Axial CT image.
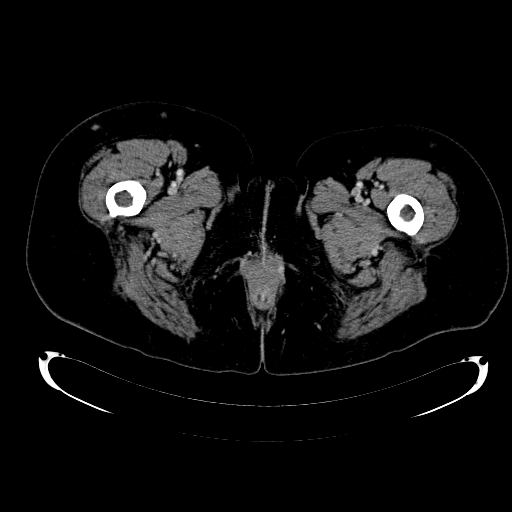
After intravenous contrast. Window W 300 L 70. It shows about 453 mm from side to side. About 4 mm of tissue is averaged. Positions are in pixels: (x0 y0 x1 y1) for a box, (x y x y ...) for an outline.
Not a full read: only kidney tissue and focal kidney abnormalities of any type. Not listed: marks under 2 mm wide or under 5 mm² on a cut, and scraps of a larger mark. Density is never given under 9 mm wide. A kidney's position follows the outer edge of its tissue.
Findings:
This slice is about 24 cm below the level of the kidneys and shows no kidney.